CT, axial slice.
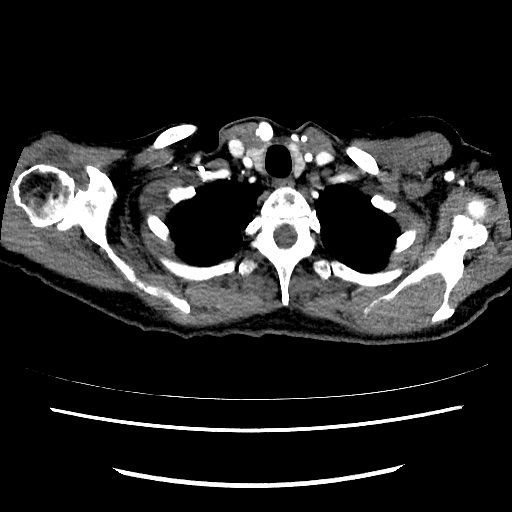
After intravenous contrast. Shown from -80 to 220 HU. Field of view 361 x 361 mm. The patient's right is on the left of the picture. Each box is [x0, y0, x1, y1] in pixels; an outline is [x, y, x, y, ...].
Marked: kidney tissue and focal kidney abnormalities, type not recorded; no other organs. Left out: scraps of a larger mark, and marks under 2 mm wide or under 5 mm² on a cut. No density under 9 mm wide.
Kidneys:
No kidney is on this slice, which lies about 21 cm above the level of the kidneys.